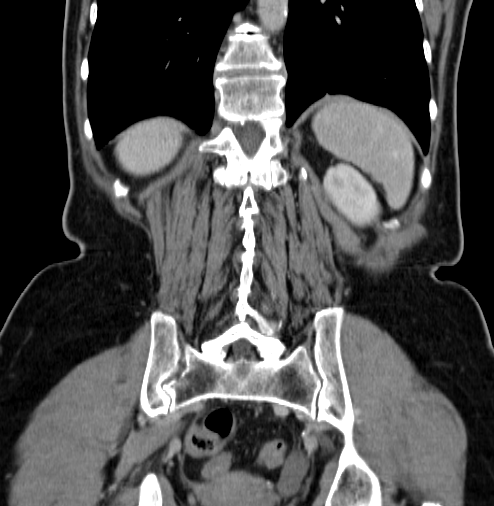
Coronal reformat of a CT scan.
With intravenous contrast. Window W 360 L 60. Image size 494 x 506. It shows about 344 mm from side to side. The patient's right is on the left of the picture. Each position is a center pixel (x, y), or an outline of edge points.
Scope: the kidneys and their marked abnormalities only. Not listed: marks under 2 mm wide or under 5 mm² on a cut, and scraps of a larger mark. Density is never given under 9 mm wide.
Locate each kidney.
The right kidney is not seen on this cut. Left kidney tissue: outline (338, 164) (347, 164) (356, 169) (365, 177) (373, 188) (380, 207) (379, 216) (373, 222) (364, 226) (357, 226) (350, 222) (337, 208) (337, 206) (328, 194) (326, 187) (324, 185) (324, 177) (331, 167) (334, 167).
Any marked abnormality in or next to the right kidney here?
No.
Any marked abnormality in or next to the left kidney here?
No. No abnormality is recorded in the left kidney on this cut.